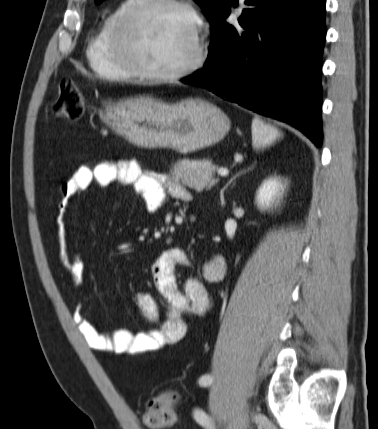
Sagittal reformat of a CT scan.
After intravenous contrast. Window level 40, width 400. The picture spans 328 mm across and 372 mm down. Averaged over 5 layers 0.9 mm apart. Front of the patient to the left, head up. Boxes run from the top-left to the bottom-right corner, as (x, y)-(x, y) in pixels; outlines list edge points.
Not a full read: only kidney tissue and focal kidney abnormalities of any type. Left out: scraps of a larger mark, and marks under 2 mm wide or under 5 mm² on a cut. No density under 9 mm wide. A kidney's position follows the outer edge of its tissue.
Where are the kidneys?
Left kidney tissue: (254, 175)-(286, 212).
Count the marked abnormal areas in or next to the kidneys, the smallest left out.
None.
No abnormality is recorded in the left kidney on this cut.